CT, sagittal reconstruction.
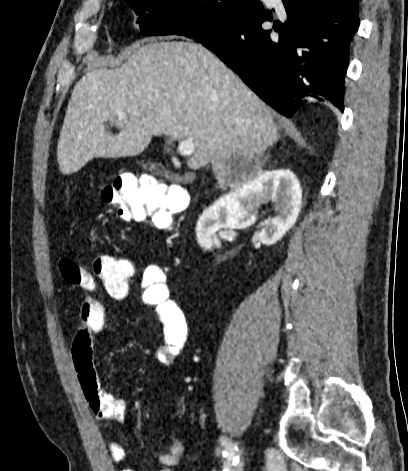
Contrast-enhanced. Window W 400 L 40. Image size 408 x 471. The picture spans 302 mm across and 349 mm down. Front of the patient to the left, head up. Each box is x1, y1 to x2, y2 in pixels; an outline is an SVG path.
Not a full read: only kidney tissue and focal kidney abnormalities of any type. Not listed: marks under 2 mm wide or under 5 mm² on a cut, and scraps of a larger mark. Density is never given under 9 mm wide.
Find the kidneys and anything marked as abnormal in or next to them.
Right kidney tissue: outline M278 169H283L292 173L296 177L301 190L299 215L295 223L279 242L271 245H264L258 242L254 237L257 230L260 228L261 223L265 219L275 216L277 214L276 205L274 203L263 204L252 213L254 215L251 221L242 227L227 228L219 232L216 235V237L212 240L211 244H202L199 242L196 235L197 222L199 217L208 207L245 185L257 176Z.
[{"finding": "mass next to the right kidney", "size": "40 x 33 mm", "density": "average density 50 HU, darker than the nearby kidney tissue (about 180 HU)", "notes": "probably adrenal", "location": "outline M230 146H256L263 148L260 158L261 160L265 162L264 165L254 179L240 188H231L221 183L213 170L212 161L219 150L222 147Z"}]